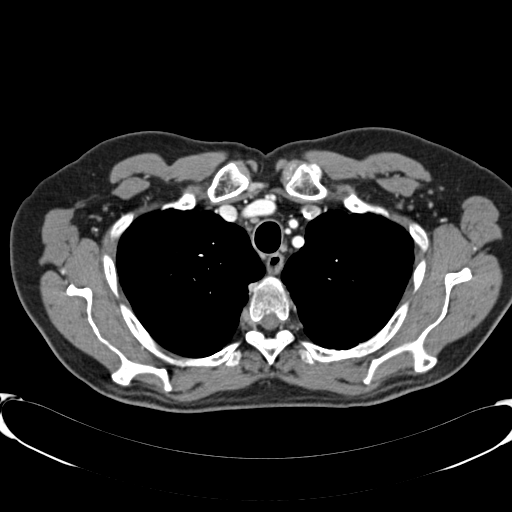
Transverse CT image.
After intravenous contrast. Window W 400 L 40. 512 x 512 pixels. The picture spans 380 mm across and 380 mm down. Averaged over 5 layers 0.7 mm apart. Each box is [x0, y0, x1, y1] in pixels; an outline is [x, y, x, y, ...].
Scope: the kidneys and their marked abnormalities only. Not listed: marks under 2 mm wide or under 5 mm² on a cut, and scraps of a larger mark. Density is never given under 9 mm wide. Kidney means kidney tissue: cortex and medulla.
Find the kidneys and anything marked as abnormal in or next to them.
The slice lies above the level of the kidneys, by about 26 cm; no kidney tissue is cut.